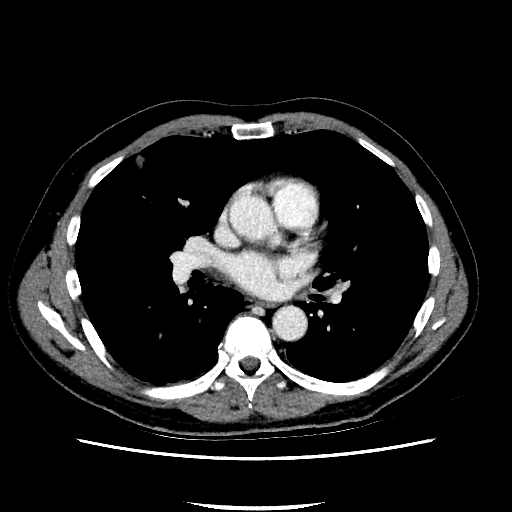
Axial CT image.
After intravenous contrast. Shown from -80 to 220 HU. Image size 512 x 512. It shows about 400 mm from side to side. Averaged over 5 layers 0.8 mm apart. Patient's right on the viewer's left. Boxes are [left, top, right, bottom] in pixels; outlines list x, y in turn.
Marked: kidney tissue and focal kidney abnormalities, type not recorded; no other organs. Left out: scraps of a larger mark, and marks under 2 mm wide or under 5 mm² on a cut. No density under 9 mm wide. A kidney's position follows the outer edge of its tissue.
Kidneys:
No kidney is on this slice, which lies roughly 13 cm above the level of the kidneys.